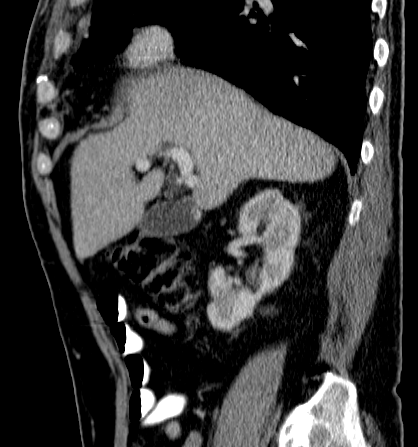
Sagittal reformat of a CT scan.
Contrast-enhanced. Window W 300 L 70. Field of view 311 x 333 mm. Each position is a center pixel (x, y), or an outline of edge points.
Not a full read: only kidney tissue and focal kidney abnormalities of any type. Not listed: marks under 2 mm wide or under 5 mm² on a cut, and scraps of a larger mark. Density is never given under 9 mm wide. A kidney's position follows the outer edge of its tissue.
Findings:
Right kidney tissue: outline (266, 189) (279, 190) (294, 205) (298, 206) (301, 219) (301, 233) (300, 240) (295, 253) (292, 274) (275, 290) (265, 295) (259, 301) (257, 306) (248, 318) (238, 323) (232, 329) (217, 329) (212, 325) (207, 318) (208, 306) (213, 299) (209, 294) (209, 278) (211, 272) (215, 268) (222, 267) (226, 271) (226, 274) (234, 280) (234, 287) (237, 290) (240, 288) (242, 285) (252, 292) (256, 292) (259, 289) (258, 277) (263, 264) (264, 256) (263, 249) (259, 245) (261, 241) (259, 239) (251, 237) (250, 235) (239, 232) (238, 226) (243, 206) (246, 202) (256, 194).
Lesion of the right kidney, at center (267, 310); seen only at its margin on this cut.